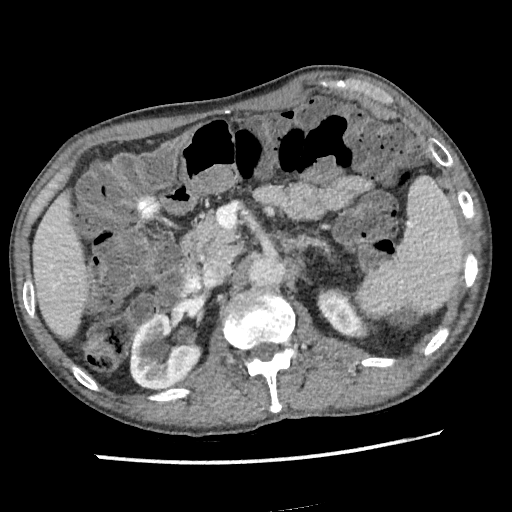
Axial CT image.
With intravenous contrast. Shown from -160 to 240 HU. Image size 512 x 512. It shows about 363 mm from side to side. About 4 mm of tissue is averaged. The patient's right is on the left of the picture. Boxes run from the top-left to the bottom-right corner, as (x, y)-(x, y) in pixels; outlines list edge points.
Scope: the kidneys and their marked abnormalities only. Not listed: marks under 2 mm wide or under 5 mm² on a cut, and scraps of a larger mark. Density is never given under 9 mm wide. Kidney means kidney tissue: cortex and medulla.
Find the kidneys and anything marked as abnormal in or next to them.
Right kidney tissue: outline (158, 314) (165, 314) (170, 318) (171, 333) (163, 335) (162, 330) (157, 330) (149, 336) (147, 340) (142, 343) (138, 354) (141, 358) (140, 364) (142, 366) (150, 365) (155, 362) (152, 369) (152, 372) (157, 375) (161, 370) (160, 366) (165, 367) (167, 365) (171, 353) (173, 355) (181, 346) (198, 346) (201, 351) (195, 365) (186, 376) (169, 387) (163, 389) (151, 389) (142, 386) (135, 380) (133, 376) (132, 377) (132, 347) (141, 327) (148, 320) (150, 320), at the level of its middle third. The left renal parenchyma is at (317, 289)-(367, 338); the slice crosses its upper third.
3.2 x 2.6 cm focal abnormality of the right kidney, outline (157, 330) (158, 331) (163, 330) (164, 335) (166, 335) (170, 333) (162, 341) (166, 345) (169, 345) (171, 347) (177, 345) (172, 351) (167, 363) (168, 367) (161, 366) (160, 367) (161, 371) (159, 372) (158, 375) (152, 373) (152, 368) (155, 363) (154, 362) (151, 365) (141, 366) (140, 365) (141, 359) (138, 356) (139, 348) (142, 342) (146, 340) (148, 336); average density 25 HU, hypodense to the adjacent parenchyma (165 HU).
The left kidney shows no marked focal abnormality here.